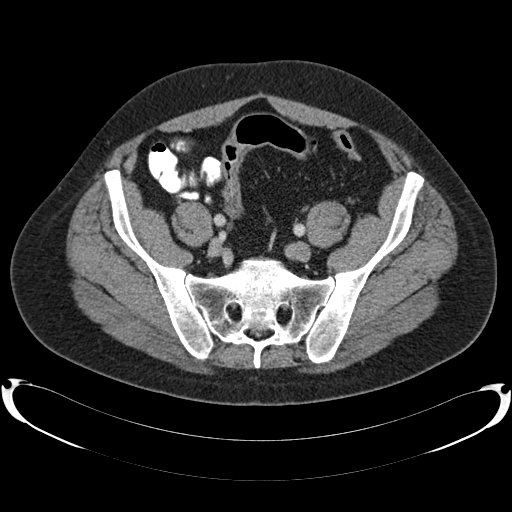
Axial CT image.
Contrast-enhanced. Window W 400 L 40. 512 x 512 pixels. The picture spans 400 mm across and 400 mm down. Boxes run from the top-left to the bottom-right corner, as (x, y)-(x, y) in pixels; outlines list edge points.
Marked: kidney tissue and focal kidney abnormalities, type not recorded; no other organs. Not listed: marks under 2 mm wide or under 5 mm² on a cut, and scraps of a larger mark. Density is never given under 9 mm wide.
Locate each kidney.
No kidney is on this slice, which lies about 10 cm below the level of the kidneys.
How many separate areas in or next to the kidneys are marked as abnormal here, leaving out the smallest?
None.